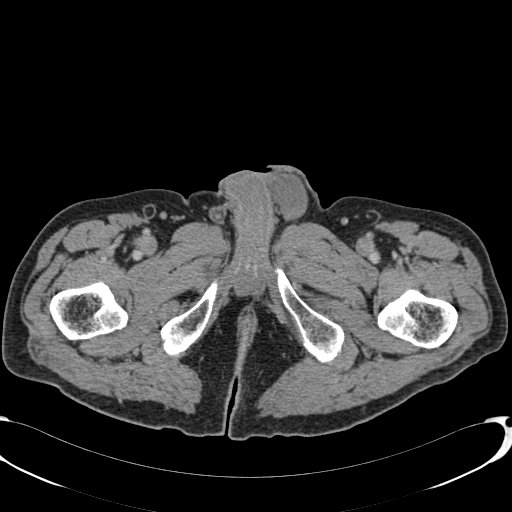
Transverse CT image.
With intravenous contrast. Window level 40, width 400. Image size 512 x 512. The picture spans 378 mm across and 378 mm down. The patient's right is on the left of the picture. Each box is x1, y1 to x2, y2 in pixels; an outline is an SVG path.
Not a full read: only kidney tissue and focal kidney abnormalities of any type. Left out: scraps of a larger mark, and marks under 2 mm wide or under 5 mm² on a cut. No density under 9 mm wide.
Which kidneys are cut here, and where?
This slice is about 20 cm below the level of the kidneys and shows no kidney.
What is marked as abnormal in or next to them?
None.